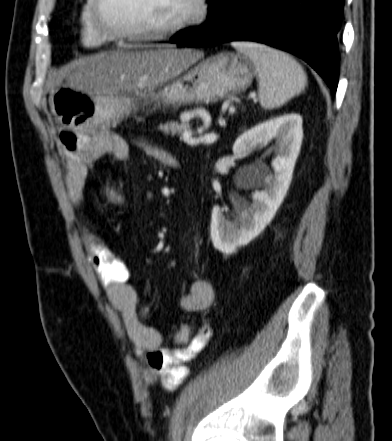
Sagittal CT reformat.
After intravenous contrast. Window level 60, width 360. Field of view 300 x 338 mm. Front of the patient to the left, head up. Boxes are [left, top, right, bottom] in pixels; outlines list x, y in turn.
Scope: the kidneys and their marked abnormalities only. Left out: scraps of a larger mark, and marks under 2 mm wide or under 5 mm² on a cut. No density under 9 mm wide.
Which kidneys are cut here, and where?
Left kidney [208, 112, 305, 258].
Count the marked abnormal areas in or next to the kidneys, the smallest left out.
None.
No focal lesion is recorded in the left kidney on this cut.